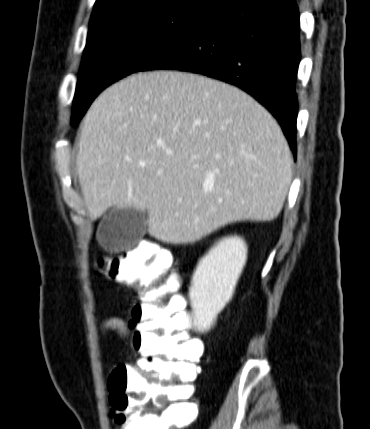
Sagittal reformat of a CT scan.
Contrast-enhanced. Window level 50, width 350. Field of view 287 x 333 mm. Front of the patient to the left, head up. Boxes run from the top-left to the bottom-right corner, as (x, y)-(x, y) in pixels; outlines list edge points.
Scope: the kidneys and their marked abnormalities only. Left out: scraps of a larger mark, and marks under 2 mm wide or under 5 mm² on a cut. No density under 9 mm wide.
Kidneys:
The right renal parenchyma is at (187, 235)-(248, 334).
No focal abnormality is marked in the right kidney on this image.